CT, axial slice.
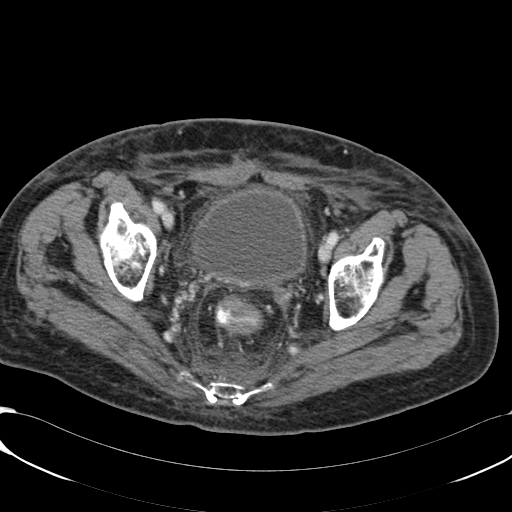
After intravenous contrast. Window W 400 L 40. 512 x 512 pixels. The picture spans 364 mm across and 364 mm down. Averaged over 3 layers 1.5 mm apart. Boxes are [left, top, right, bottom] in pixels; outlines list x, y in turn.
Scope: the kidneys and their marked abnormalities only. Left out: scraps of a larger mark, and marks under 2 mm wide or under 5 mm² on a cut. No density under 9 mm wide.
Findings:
No kidney is on this slice, which lies about 12 cm below the level of the kidneys.